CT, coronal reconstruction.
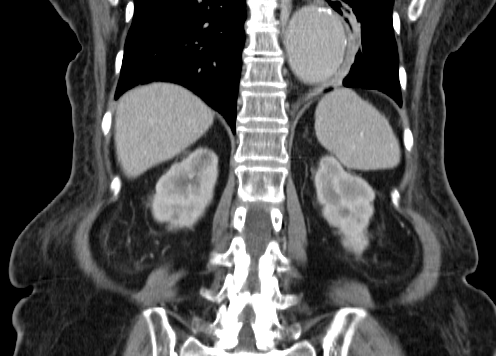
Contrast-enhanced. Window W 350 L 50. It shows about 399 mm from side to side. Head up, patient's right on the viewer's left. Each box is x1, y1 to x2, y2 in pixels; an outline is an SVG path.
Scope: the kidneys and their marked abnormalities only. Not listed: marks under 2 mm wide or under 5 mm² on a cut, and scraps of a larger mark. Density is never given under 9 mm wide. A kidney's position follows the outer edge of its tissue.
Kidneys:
Right kidney tissue: outline M197 147H208L212 151H214L217 156V176L213 195L203 215L193 226L189 228L184 227L181 229H175L172 226L164 224L155 216L153 212V200L157 183L159 179L175 162H179L181 159L187 158L190 153H192Z. The left renal parenchyma is at x1=312 y1=153 x2=377 y2=256.
| Finding and side | Description | Size on this cut | Attenuation | Position |
|---|---|---|---|---|
| abnormality, right kidney | lateral part | 1.1 x 0.6 cm | - | x1=145 y1=193 x2=155 y2=208 |
| abnormality, right kidney | smaller than 5 mm in this plane | - | - | x1=172 y1=213 x2=180 y2=220 |
| abnormality, right kidney | upper pole | 1.1 x 0.7 cm | - | x1=178 y1=150 x2=193 y2=159 |
| abnormality, right kidney | upper pole | 0.9 x 0.6 cm | - | x1=199 y1=153 x2=213 y2=163 |